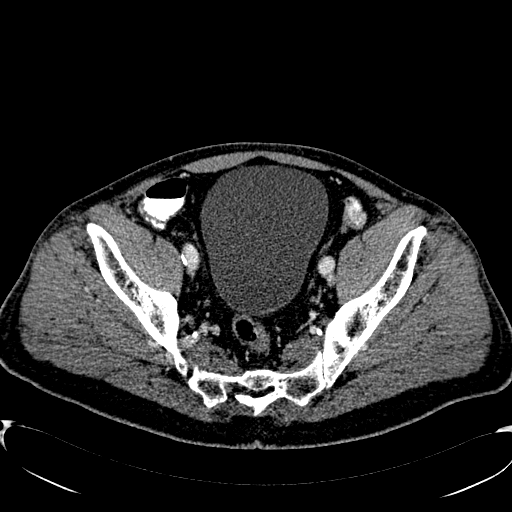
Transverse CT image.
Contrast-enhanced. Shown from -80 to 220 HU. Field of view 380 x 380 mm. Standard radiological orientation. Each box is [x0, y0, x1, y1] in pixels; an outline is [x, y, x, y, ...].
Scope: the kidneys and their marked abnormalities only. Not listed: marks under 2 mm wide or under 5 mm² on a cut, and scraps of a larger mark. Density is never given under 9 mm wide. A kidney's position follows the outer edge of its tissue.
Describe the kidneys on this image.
This slice is about 12 cm below the level of the kidney and shows no kidney.